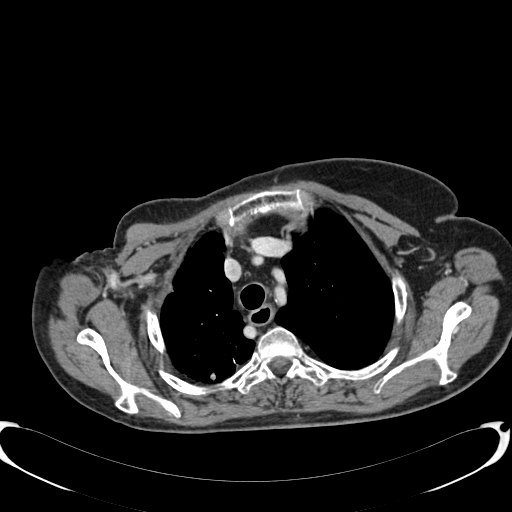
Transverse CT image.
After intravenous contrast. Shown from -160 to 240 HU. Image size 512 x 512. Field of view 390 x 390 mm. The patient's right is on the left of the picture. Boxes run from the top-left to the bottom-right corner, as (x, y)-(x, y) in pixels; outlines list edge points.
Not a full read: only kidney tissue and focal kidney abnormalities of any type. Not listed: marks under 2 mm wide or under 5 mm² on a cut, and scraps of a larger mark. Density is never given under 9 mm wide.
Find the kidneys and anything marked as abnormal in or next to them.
The slice lies above the level of the kidney, by about 23 cm; no kidney tissue is cut.